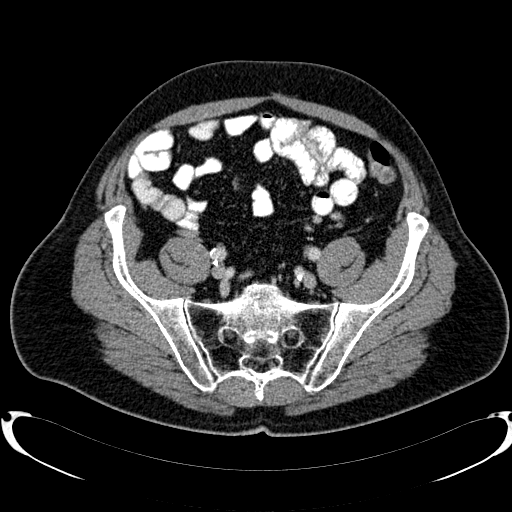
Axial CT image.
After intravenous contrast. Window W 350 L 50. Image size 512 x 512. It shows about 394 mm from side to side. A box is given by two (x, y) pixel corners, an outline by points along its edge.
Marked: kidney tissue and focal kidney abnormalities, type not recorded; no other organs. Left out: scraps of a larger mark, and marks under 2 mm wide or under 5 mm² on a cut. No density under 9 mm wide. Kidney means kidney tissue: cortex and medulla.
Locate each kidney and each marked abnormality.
This slice is about 9 cm below the level of the kidneys and shows no kidney.